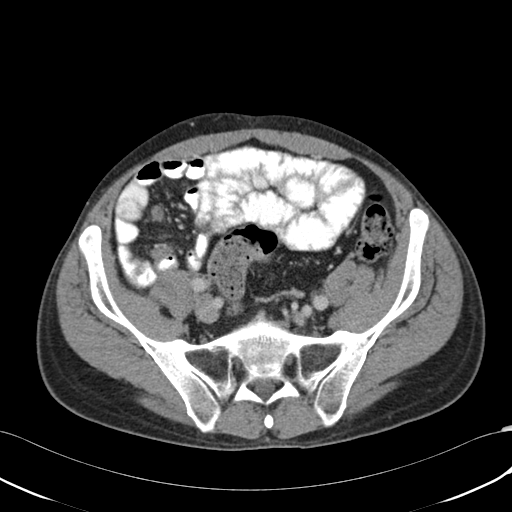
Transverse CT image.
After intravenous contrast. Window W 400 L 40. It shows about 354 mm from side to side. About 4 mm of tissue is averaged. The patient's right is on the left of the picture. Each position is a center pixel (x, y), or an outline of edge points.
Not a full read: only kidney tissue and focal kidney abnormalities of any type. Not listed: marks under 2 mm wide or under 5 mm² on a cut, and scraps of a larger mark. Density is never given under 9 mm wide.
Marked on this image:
No kidney is on this slice, which lies roughly 7 cm below the level of the kidneys.